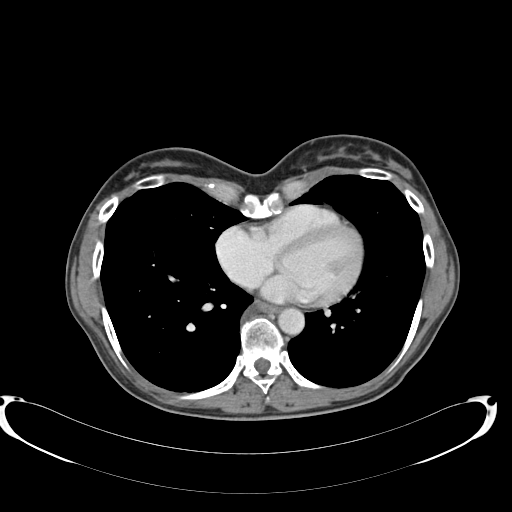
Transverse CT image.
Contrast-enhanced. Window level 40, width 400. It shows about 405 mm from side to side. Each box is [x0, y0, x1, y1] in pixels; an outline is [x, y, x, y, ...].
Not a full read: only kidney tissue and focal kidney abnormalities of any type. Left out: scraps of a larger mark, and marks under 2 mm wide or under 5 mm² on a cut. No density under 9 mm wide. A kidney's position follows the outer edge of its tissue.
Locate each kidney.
No kidney is on this slice, which lies roughly 9 cm above the level of the kidney.
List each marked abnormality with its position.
None.